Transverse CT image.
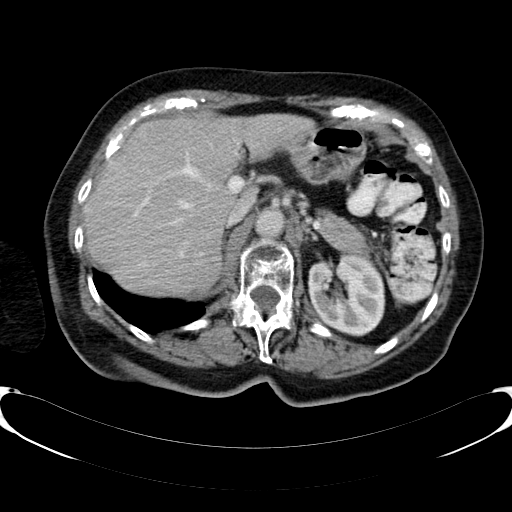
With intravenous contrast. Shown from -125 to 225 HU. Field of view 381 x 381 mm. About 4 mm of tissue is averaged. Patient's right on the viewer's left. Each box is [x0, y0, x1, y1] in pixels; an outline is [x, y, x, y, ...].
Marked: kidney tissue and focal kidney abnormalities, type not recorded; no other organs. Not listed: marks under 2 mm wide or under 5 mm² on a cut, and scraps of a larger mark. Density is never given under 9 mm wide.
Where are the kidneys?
No right kidney on this image. Left kidney tissue: [307, 253, 386, 338].
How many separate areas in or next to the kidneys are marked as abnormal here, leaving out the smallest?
None.
No focal abnormality is recorded in the left kidney on this cut.